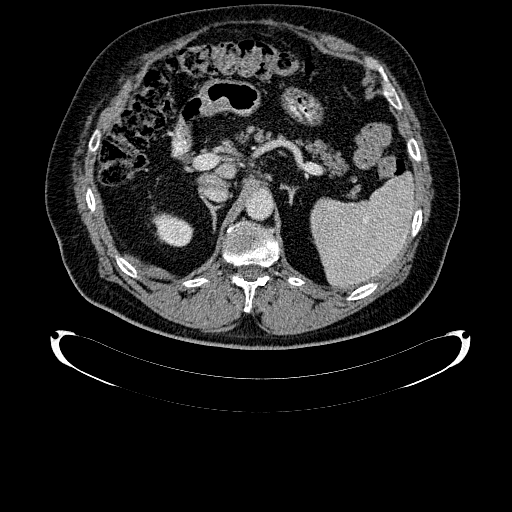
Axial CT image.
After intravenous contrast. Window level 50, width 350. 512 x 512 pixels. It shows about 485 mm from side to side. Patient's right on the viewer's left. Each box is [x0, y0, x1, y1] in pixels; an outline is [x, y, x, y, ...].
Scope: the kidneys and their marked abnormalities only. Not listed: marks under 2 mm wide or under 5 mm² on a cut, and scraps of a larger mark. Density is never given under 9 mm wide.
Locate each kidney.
Right kidney tissue: [150, 211, 195, 248], cut through its upper pole. The left kidney ends at about this level.
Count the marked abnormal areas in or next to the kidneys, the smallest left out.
None.
The right kidney shows no marked abnormality here.